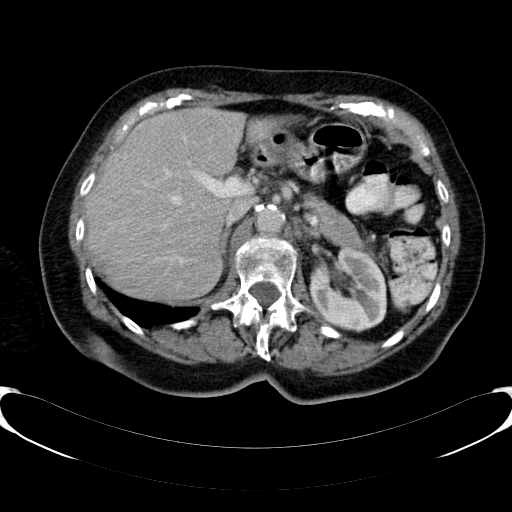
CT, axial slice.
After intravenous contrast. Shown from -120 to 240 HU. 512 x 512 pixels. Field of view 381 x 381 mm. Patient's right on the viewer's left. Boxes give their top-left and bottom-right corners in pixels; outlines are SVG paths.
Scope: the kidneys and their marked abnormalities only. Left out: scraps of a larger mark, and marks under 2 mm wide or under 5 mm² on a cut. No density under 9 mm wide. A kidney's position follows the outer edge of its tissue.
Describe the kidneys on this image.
No right kidney on this image. Left kidney tissue: outline M343 249L360 251L374 262L380 268L387 287V313L385 314L383 321L372 328H366L362 331L344 329L331 324L315 304L310 293L311 279L314 274L327 284L335 294L342 298L350 297L352 283L356 278L345 270L340 264L339 255Z, cut through its interpolar region.
No focal abnormality is marked in the left kidney on this image.